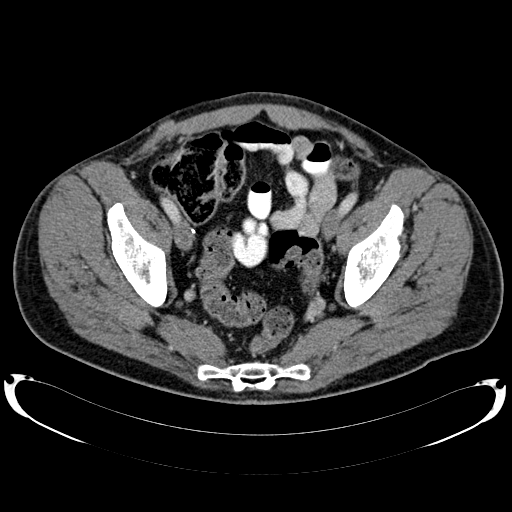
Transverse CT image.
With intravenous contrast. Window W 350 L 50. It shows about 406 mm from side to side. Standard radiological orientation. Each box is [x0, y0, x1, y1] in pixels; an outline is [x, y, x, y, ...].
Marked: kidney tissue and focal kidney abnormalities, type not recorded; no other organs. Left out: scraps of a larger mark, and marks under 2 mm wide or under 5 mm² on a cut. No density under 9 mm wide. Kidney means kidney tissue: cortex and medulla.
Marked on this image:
This slice is about 13 cm below the level of the kidneys and shows no kidney.